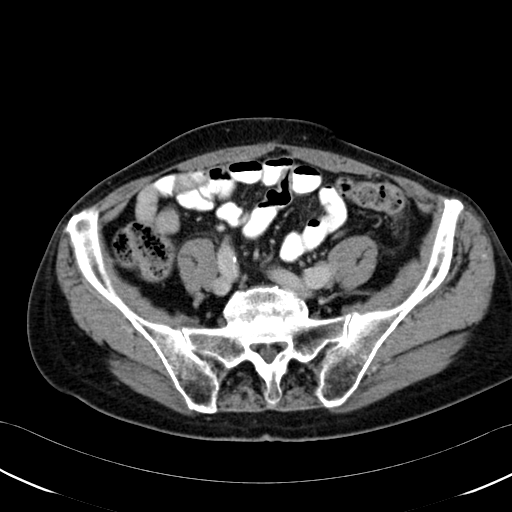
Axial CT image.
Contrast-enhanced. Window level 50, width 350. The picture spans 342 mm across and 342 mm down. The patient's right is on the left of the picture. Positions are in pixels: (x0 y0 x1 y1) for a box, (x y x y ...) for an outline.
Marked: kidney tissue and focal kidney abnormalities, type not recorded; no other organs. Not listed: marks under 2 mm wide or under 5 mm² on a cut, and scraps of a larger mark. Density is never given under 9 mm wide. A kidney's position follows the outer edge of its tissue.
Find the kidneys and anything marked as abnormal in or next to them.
No kidney is on this slice, which lies about 5 cm below the level of the kidneys.